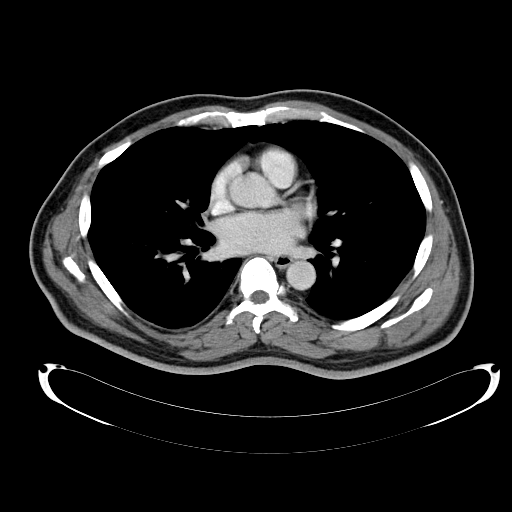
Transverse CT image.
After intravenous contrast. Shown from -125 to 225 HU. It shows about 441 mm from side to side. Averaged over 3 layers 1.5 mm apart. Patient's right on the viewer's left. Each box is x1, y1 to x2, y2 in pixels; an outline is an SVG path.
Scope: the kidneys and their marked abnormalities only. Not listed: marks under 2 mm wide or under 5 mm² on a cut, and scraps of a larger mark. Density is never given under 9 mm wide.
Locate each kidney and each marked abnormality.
This slice is roughly 11 cm above the level of the kidneys and shows no kidney.